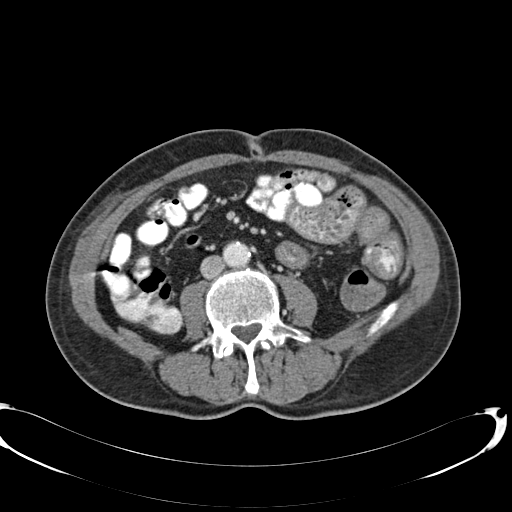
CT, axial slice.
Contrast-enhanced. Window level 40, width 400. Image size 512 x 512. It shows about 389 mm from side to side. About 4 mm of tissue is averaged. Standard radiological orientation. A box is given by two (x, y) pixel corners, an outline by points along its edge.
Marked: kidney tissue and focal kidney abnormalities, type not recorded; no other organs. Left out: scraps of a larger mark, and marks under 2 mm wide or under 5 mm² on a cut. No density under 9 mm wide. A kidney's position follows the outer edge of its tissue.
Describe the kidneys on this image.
This slice is less than 3 cm below the level of the kidney and shows no kidney.